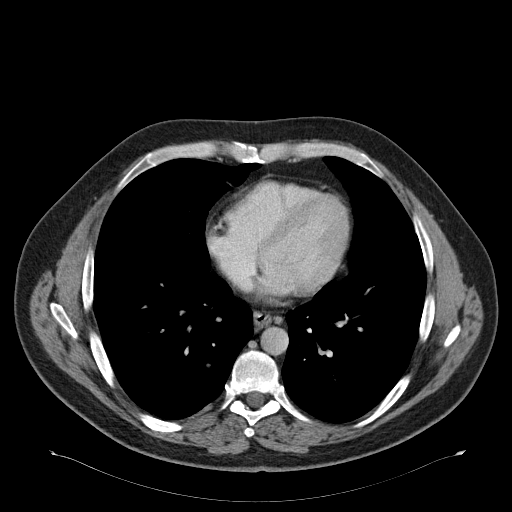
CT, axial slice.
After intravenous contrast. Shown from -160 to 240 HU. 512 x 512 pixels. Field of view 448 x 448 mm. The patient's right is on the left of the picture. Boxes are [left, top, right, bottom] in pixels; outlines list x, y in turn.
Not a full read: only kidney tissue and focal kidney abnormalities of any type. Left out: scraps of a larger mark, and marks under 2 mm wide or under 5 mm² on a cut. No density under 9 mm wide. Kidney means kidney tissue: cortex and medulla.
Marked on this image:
This slice is roughly 11 cm above the level of the kidneys and shows no kidney.